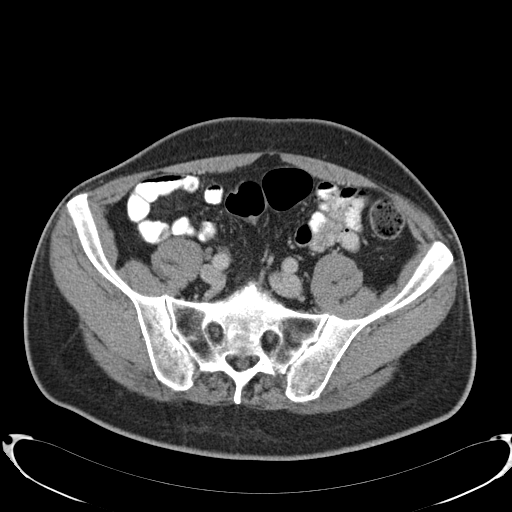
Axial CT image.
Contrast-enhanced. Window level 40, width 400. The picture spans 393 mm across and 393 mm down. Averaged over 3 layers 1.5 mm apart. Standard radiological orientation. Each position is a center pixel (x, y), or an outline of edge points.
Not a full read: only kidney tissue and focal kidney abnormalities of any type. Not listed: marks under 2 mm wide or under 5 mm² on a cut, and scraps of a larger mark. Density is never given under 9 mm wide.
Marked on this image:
This slice is about 7 cm below the level of the kidneys and shows no kidney.